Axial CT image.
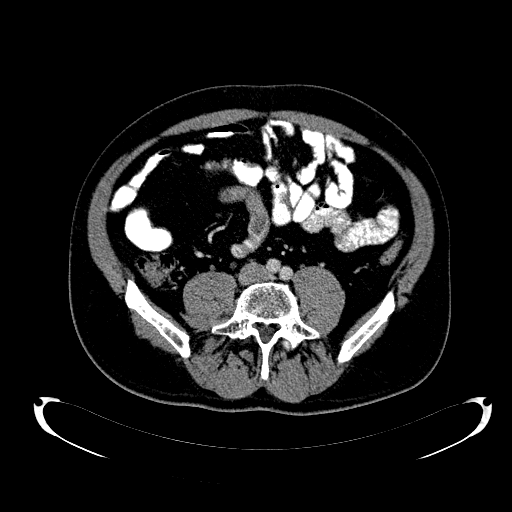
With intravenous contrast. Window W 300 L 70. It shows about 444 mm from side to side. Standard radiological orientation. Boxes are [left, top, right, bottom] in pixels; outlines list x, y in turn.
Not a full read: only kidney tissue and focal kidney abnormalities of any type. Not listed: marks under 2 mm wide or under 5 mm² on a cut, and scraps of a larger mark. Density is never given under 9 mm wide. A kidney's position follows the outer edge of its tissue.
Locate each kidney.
This slice is about 3 cm below the level of the kidneys and shows no kidney.
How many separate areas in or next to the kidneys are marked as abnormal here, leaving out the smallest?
None.